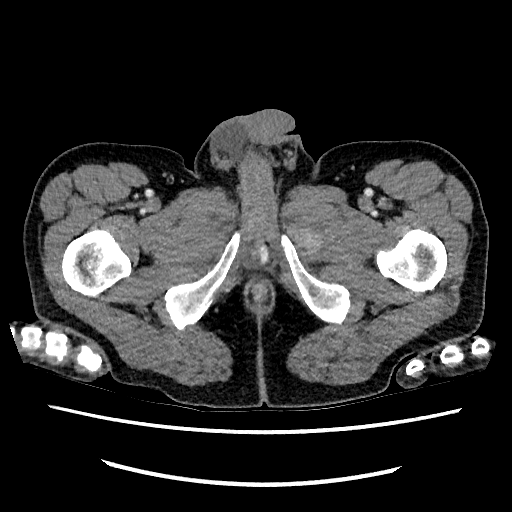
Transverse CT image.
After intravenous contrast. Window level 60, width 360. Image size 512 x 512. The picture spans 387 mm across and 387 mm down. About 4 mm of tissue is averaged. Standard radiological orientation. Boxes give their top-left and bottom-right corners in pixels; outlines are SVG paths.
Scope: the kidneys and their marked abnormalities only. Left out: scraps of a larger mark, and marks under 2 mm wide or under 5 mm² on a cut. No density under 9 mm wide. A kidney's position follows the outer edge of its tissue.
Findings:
This slice is about 24 cm below the level of the kidney and shows no kidney.